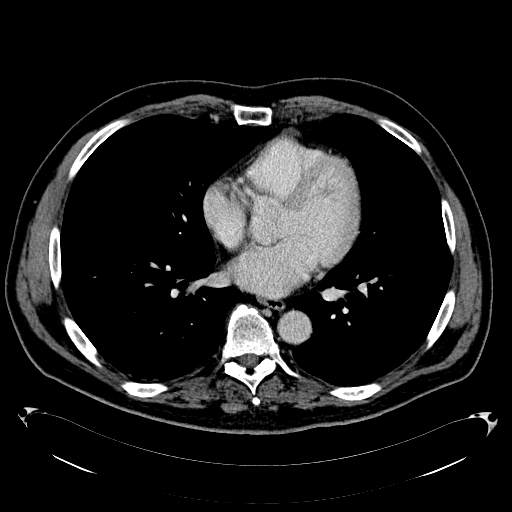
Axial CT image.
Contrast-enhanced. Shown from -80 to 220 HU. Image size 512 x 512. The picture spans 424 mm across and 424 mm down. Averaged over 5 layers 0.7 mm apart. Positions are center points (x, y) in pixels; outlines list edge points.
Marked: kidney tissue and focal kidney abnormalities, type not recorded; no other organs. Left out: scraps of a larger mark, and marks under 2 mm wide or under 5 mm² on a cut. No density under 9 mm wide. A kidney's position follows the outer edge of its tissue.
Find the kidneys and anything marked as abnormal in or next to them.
The slice lies above the level of the kidney, by about 11 cm; no kidney tissue is cut.